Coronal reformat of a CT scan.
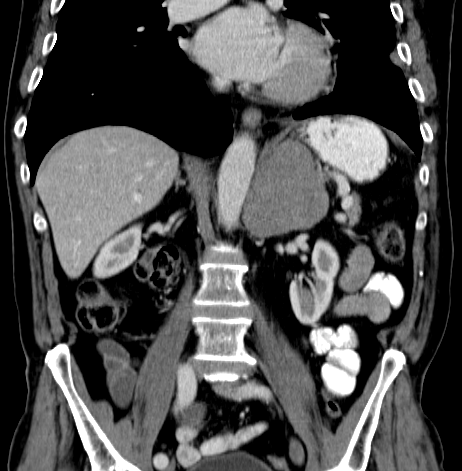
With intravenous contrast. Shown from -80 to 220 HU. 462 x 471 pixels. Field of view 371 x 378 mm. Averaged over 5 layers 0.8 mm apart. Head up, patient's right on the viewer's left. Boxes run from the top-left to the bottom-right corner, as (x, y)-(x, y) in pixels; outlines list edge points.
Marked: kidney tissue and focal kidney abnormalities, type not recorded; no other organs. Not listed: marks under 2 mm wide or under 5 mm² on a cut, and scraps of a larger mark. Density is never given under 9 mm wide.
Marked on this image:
Right kidney tissue: (91, 224)-(143, 280). Left kidney (287, 238)-(341, 326).
No focal abnormality is recorded in either kidney on this cut.